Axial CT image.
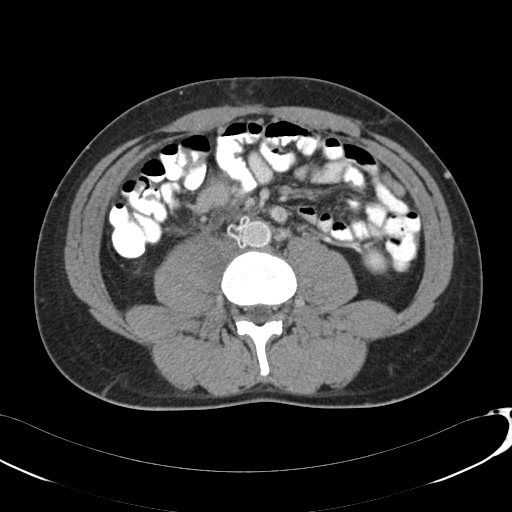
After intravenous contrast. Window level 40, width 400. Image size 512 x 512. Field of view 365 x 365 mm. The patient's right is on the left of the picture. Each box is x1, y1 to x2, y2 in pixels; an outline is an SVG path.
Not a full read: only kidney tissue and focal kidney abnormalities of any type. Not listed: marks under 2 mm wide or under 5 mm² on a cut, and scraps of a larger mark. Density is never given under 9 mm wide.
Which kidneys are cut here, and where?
This cut lies at the very end of the right kidney. Left kidney x1=363 y1=248 x2=388 y2=274; the slice crosses its lower third.
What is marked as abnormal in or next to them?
The left kidney shows no marked abnormality here.